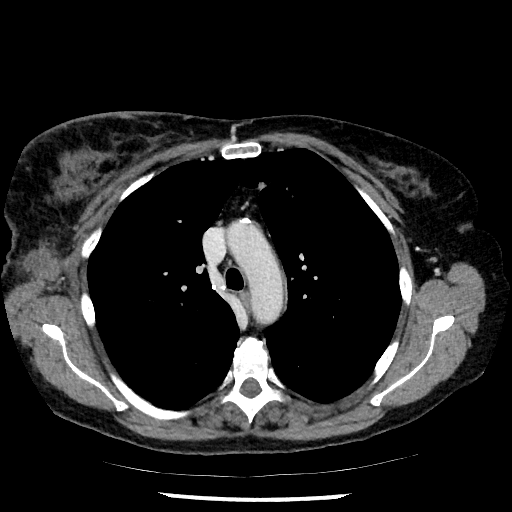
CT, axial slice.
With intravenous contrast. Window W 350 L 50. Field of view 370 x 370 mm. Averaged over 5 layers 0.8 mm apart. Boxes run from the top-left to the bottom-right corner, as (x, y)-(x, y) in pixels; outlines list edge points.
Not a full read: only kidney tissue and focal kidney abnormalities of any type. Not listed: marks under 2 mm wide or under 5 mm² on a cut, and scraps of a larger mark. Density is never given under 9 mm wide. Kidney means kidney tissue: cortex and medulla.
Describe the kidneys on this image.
No kidney is on this slice, which lies about 19 cm above the level of the kidneys.